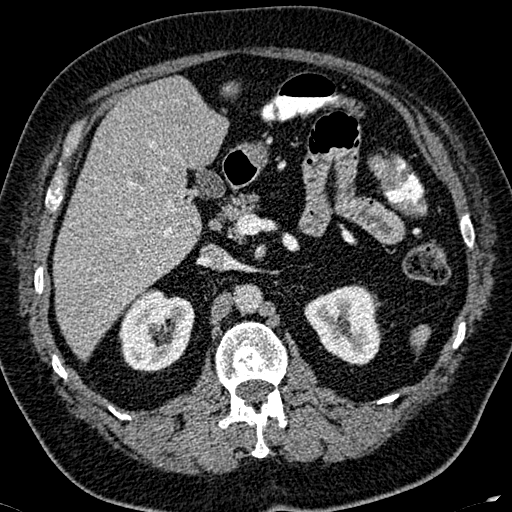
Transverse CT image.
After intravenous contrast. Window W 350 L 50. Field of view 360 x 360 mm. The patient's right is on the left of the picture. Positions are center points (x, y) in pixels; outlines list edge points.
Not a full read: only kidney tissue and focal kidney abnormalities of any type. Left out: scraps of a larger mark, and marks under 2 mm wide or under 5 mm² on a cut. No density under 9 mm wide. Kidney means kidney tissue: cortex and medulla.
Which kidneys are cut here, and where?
Right kidney tissue: outline (154, 290) (158, 290) (159, 292) (164, 294) (166, 299) (178, 297) (183, 300) (186, 300) (192, 306) (195, 313) (195, 321) (193, 322) (191, 337) (189, 338) (188, 346) (186, 347) (182, 356) (178, 360) (176, 360) (171, 366) (160, 368) (158, 371) (142, 371) (129, 366) (125, 361) (124, 355) (122, 354) (122, 341) (121, 337) (119, 336) (119, 331) (121, 330) (122, 320) (124, 319) (127, 311) (131, 308) (132, 304) (136, 302) (138, 299) (140, 299) (144, 294) (153, 292), at the level of its upper third. Left kidney tissue: outline (348, 286) (366, 287) (373, 296) (375, 303) (375, 320) (378, 324) (378, 330) (380, 331) (381, 341) (377, 353) (366, 364) (348, 363) (342, 358) (336, 356) (335, 354) (330, 353) (321, 343) (319, 335) (311, 326) (306, 316) (307, 304) (312, 302) (313, 300) (318, 299) (321, 296) (326, 296) (327, 294) (333, 292) (334, 290) (339, 289) (340, 287), at the level of its upper third.
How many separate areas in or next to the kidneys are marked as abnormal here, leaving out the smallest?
None.
No abnormality is recorded in either kidney on this cut.